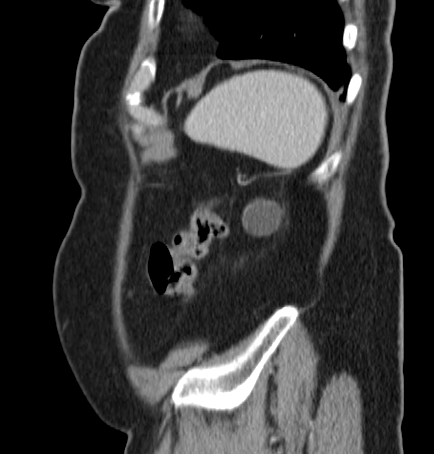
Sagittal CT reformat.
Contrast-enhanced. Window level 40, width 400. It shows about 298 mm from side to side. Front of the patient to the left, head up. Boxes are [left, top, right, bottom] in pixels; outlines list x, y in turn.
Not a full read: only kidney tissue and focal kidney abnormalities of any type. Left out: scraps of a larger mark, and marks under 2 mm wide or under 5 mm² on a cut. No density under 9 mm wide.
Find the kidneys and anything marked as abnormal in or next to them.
No left kidney tissue is outlined on this cut, only the lesion.
[{"finding": "lesion", "kidney": "left", "size": "28 x 26 mm", "density": "mean about 0 HU, close to water in density", "location": "[242, 197, 283, 238]"}]